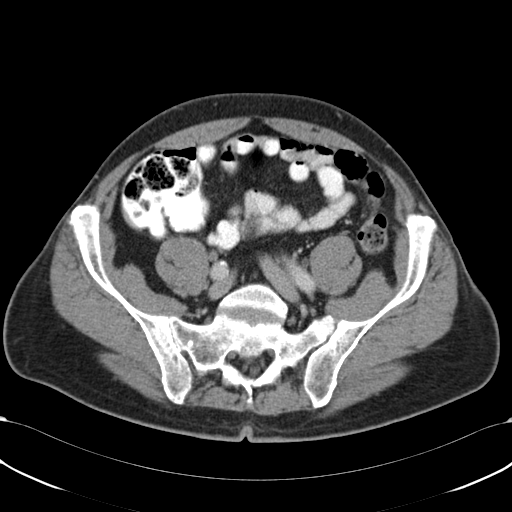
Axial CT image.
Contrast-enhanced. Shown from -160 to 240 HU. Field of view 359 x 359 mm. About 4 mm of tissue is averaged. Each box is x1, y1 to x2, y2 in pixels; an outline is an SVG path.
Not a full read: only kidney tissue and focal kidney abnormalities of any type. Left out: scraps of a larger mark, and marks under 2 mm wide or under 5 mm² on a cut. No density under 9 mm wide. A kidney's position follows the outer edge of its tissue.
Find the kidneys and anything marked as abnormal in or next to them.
No kidney is on this slice, which lies about 6 cm below the level of the kidneys.